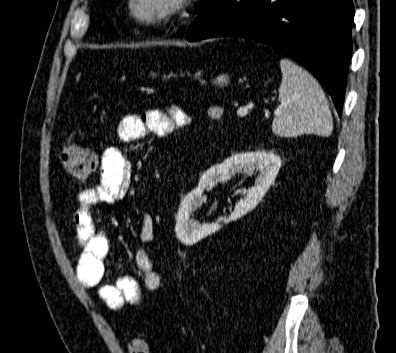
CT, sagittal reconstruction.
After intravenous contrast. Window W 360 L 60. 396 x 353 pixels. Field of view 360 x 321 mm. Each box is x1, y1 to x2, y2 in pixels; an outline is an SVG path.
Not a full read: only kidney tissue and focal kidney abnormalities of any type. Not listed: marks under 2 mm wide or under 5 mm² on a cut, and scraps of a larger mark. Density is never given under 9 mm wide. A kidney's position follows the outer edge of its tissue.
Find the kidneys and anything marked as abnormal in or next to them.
The left renal parenchyma is at x1=173 y1=150 x2=283 y2=248.
No focal abnormality is marked in the left kidney on this image.